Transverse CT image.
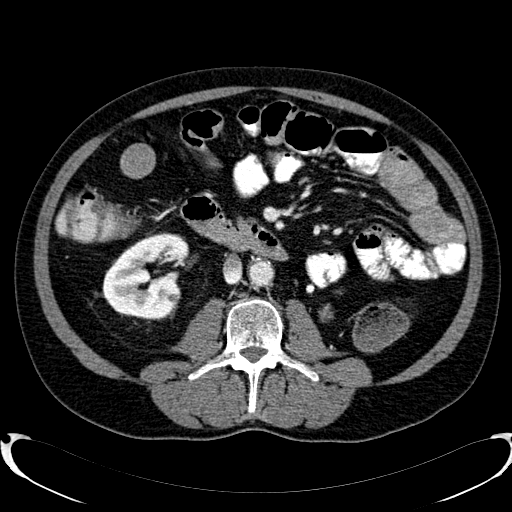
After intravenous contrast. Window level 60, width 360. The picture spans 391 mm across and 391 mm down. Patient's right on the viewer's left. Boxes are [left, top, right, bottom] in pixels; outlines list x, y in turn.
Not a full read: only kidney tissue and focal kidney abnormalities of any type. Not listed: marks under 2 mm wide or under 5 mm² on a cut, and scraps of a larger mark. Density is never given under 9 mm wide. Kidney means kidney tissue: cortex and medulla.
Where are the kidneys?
The right renal parenchyma is at [101, 232, 191, 322], cut through its interpolar region. The left kidney is absent.
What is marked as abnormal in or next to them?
Abnormality of the right kidney, posteromedial part, 9 mm, at [166, 292, 180, 302].